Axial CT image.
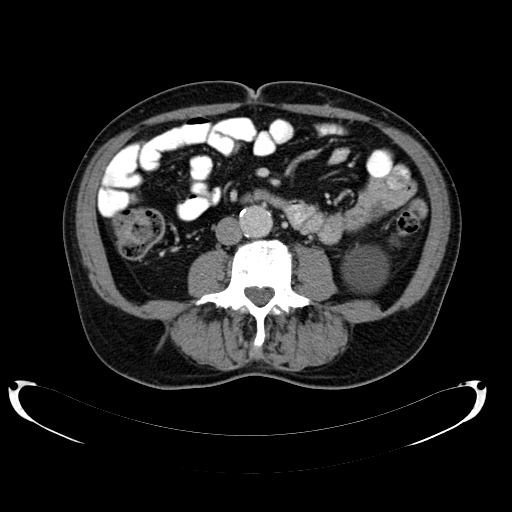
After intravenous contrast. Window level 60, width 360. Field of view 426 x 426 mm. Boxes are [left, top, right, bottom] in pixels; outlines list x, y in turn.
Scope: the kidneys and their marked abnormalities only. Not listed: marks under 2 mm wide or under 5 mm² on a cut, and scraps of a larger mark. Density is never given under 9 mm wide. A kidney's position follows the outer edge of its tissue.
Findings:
No right kidney on this image. On the left, this cut meets only the abnormality; it joins the kidney tissue on other slices.
Abnormality of the left kidney, 4.3 x 4.2 cm, outline [358, 244, 370, 244, 379, 246, 388, 255, 390, 260, 390, 272, 388, 278, 380, 290, 374, 294, 362, 294, 353, 291, 345, 285, 341, 275, 343, 256, 355, 245]; mean about 5 HU, near water density.